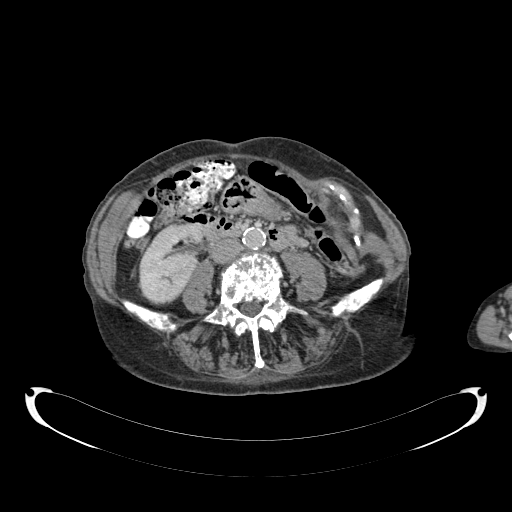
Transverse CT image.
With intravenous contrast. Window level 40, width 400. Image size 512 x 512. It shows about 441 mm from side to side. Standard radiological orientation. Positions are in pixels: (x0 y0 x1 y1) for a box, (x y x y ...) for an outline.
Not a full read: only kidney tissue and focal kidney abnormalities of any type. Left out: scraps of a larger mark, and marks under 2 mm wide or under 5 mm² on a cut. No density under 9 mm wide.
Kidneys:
Right kidney tissue: outline (175 224 191 224 198 226 202 231 203 238 198 244 195 244 189 238 185 238 181 240 163 258 164 259 174 253 187 254 188 252 197 260 197 266 184 289 175 299 164 304 157 304 148 300 141 291 139 265 147 247 158 233 170 225). No left kidney on this image.
No focal abnormality is marked in the right kidney on this image.